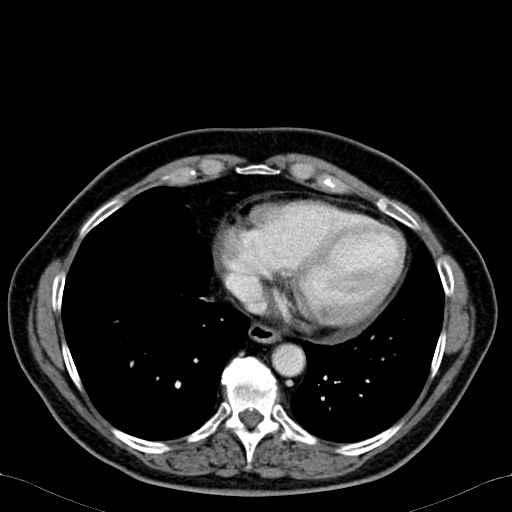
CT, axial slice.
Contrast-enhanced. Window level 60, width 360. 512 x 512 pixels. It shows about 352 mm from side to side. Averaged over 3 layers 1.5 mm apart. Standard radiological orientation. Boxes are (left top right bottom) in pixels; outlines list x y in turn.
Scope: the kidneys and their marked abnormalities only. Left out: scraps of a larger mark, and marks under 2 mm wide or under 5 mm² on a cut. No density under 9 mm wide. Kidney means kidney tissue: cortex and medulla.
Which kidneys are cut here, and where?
No kidney is on this slice, which lies roughly 8 cm above the level of the kidney.
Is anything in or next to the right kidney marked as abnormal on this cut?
No.
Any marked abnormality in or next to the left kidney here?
No.